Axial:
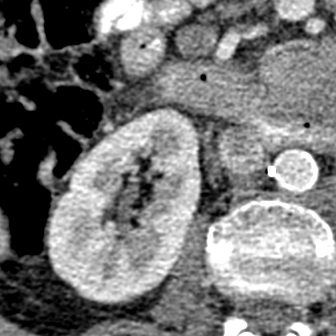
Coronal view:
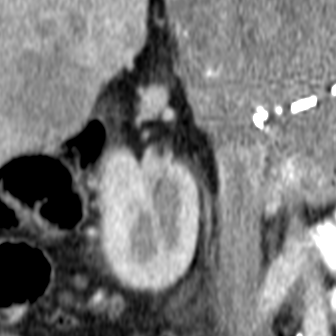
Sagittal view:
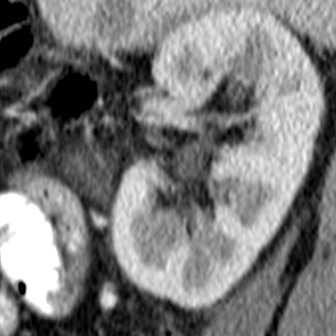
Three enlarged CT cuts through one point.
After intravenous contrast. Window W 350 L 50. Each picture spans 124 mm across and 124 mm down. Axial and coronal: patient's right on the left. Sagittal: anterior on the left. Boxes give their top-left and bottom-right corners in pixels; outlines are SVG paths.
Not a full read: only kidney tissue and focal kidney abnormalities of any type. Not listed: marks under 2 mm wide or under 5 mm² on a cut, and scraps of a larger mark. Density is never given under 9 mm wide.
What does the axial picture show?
Right kidney x1=45 y1=107 x2=204 y2=306.
The right kidney shows no marked lesion here.
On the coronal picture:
Right kidney tissue: x1=97 y1=147 x2=202 y2=292.
No lesion is recorded in the right kidney on this cut.
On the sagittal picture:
Right kidney x1=109 y1=8 x2=326 y2=310.
No lesion is recorded in the right kidney on this cut.